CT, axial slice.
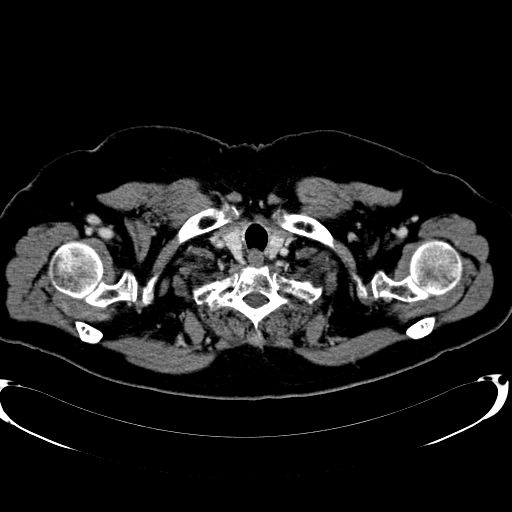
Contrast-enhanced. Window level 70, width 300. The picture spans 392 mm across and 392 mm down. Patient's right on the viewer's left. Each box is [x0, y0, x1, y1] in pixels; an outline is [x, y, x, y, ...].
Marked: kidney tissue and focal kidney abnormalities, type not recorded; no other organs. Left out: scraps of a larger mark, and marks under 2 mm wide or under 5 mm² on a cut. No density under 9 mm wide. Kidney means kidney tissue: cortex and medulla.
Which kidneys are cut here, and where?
The slice lies above the level of the kidneys, by roughly 23 cm; no kidney tissue is cut.
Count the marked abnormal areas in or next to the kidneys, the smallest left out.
None.